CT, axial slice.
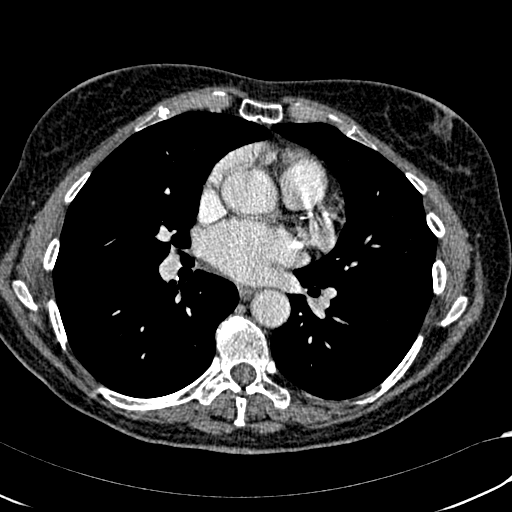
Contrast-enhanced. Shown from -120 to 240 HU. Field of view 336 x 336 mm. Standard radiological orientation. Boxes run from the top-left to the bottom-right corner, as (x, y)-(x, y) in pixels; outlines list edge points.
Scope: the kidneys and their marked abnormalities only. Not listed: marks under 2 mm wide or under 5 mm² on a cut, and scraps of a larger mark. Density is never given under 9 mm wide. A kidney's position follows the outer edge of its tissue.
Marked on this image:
The slice lies above the level of the kidneys, by about 12 cm; no kidney tissue is cut.